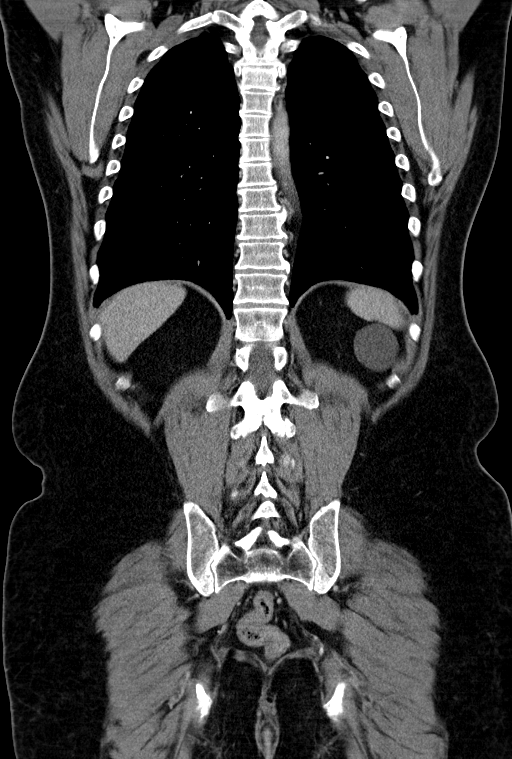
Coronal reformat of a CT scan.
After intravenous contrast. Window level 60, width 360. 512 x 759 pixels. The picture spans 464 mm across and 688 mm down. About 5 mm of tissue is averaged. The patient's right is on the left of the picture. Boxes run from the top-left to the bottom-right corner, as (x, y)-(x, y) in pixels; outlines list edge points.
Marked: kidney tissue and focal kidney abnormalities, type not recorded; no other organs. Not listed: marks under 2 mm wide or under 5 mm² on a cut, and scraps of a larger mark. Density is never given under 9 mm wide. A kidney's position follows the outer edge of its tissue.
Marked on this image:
No right kidney on this image. On the left, this cut meets only the focal lesion; it joins the kidney tissue on other slices.
| Finding and side | Description | Size on this cut | Attenuation | Position |
|---|---|---|---|---|
| focal lesion, left kidney | - | 43 x 39 mm | mean about 0 HU, near water density | outline (369, 324) (386, 325) (391, 329) (392, 333) (396, 338) (398, 344) (395, 361) (385, 370) (373, 370) (367, 367) (358, 360) (355, 353) (354, 344) (358, 331) |